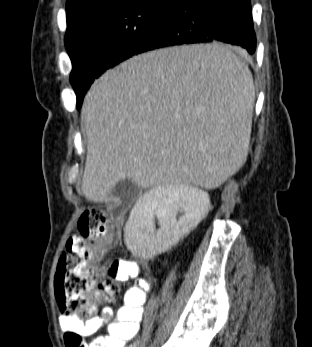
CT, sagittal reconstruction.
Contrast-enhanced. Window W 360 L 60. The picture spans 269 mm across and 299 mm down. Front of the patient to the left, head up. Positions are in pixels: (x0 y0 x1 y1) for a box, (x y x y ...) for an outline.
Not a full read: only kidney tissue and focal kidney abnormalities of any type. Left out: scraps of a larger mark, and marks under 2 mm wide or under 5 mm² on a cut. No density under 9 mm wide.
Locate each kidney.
The right renal parenchyma is at (121 181 212 263).
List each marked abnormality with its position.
No abnormality is recorded in the right kidney on this cut.